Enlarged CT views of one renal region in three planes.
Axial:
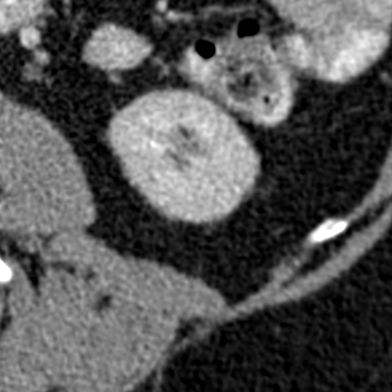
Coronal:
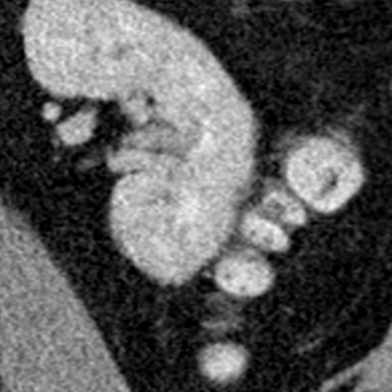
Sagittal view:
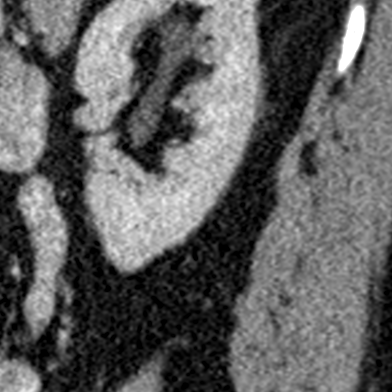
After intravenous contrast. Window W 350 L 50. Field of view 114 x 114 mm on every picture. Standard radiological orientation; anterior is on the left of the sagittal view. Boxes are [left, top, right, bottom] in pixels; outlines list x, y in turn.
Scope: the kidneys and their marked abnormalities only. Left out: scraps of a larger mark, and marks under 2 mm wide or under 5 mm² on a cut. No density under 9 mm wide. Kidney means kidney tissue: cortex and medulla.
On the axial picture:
Left kidney [104, 86, 258, 226], cut through its lower pole.
No focal abnormality is marked in the left kidney on this image.
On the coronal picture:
Left kidney [20, 0, 259, 288].
The left kidney shows no marked abnormality here.
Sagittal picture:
Left kidney [72, 0, 263, 274] (partly outside the picture).
The left kidney shows no marked abnormality here.